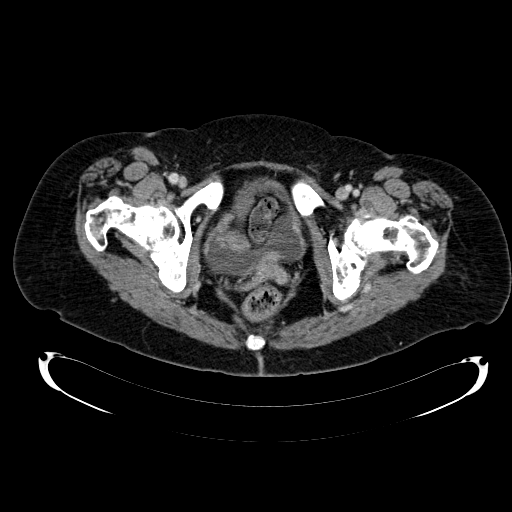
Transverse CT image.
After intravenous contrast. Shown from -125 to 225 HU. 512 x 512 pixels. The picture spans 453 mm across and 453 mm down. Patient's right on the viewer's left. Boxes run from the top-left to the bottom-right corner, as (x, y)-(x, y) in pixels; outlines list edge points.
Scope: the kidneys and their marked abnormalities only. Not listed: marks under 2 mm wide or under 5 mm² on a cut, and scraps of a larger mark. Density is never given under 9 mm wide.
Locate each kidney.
This slice is roughly 17 cm below the level of the kidneys and shows no kidney.
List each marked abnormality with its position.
None.